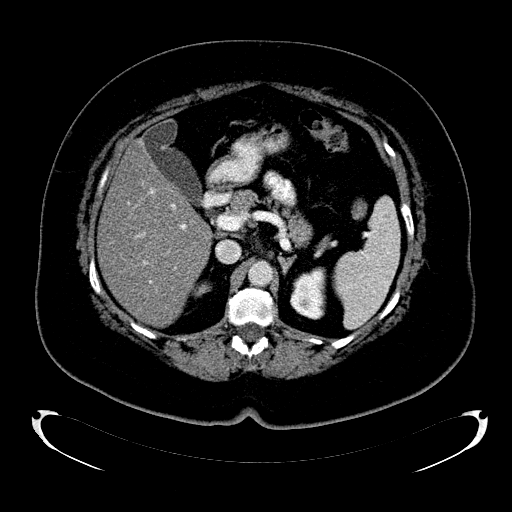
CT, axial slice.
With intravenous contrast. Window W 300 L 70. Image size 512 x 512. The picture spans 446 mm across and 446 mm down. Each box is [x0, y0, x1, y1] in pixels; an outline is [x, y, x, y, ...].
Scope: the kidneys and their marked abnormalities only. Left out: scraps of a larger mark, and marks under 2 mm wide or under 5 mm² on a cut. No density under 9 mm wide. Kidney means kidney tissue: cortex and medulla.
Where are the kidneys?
The right renal parenchyma is at [194, 283, 212, 297]. The left renal parenchyma is at [288, 267, 327, 321]; the slice crosses its upper pole.
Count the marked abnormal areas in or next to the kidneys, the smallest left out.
One.
- The left kidney has a focal lesion of 9 x 7 mm, posteromedial part, at [299, 299, 311, 309].
No focal lesion is recorded in the right kidney on this cut.